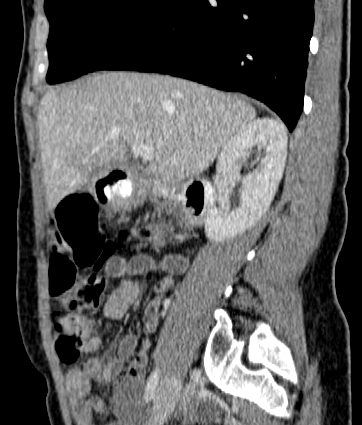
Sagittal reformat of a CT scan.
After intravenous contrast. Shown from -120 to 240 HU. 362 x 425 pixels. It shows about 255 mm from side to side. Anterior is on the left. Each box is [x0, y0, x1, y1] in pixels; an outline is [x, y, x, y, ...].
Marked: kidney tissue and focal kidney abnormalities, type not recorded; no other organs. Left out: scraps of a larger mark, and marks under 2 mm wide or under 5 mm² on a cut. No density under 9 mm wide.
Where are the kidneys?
Right kidney [204, 113, 290, 243].
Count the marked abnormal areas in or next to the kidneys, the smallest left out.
None.
No focal lesion is recorded in the right kidney on this cut.